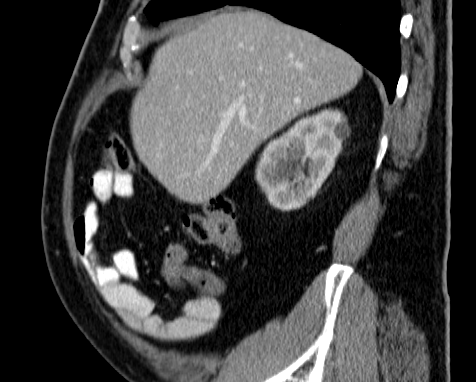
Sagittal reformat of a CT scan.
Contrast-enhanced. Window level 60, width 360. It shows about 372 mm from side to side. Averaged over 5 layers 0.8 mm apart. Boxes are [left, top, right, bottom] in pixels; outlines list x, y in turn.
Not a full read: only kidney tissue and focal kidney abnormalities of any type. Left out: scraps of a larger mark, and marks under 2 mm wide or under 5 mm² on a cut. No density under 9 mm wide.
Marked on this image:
Right kidney tissue: outline [326, 110, 337, 111, 340, 113, 342, 121, 336, 124, 334, 128, 334, 133, 343, 142, 326, 180, 319, 191, 312, 198, 305, 204, 297, 208, 281, 209, 272, 205, 260, 191, 256, 176, 257, 163, 263, 151, 272, 140, 279, 136, 284, 136, 286, 138, 287, 137, 285, 133, 298, 121].
| Finding and side | Description | Size on this cut | Attenuation | Position |
|---|---|---|---|---|
| lesion, right kidney | - | 25 by 17 mm | about 20 HU inside, darker than the nearby kidney tissue (about 70 HU) | [272, 158, 302, 186] |
| lesion, right kidney | posterior part | 16 by 14 mm | mean about 15 HU, near water density, hypodense to the adjacent parenchyma (115 HU) | [333, 120, 352, 141] |